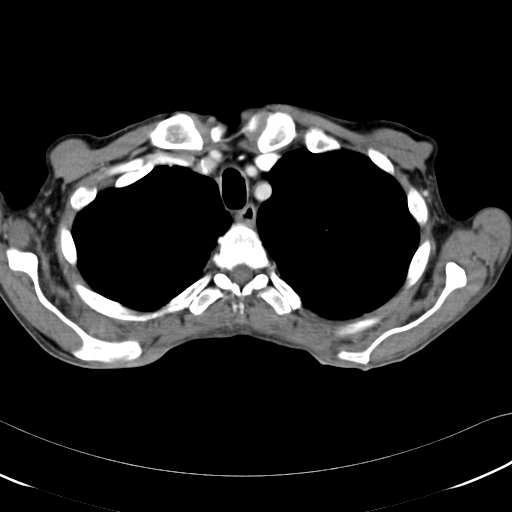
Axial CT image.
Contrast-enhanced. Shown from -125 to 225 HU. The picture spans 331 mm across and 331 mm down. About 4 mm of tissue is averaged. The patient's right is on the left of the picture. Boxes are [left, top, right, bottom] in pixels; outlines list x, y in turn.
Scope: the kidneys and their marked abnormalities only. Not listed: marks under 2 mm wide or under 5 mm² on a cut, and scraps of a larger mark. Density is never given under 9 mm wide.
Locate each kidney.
No kidney is on this slice, which lies roughly 20 cm above the level of the kidneys.
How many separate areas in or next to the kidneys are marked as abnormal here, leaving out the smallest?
None.